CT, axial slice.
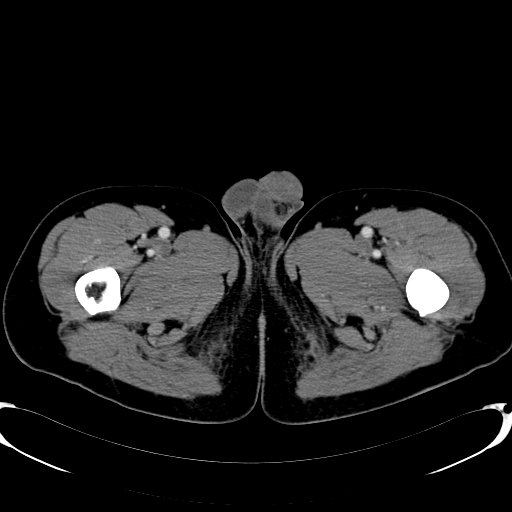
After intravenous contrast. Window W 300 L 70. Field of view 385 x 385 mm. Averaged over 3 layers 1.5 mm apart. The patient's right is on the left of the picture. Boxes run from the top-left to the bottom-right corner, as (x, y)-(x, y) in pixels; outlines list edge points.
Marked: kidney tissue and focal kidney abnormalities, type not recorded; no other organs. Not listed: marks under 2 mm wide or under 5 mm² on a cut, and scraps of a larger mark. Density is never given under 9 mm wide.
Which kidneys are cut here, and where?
No kidney is on this slice, which lies about 24 cm below the level of the kidneys.
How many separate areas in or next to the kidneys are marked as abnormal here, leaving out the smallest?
None.